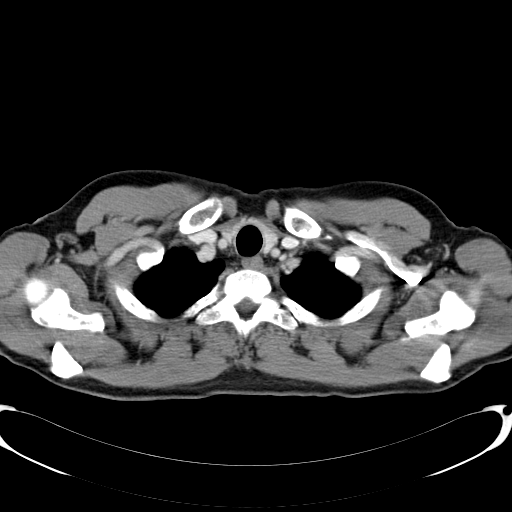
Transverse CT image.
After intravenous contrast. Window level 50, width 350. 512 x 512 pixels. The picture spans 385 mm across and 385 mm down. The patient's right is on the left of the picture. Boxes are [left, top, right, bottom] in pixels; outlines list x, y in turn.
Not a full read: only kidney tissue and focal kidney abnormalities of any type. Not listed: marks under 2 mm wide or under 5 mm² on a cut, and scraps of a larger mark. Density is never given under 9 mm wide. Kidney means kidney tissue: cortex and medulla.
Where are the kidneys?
This slice is about 30 cm above the level of the kidneys and shows no kidney.
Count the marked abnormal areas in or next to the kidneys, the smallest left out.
None.